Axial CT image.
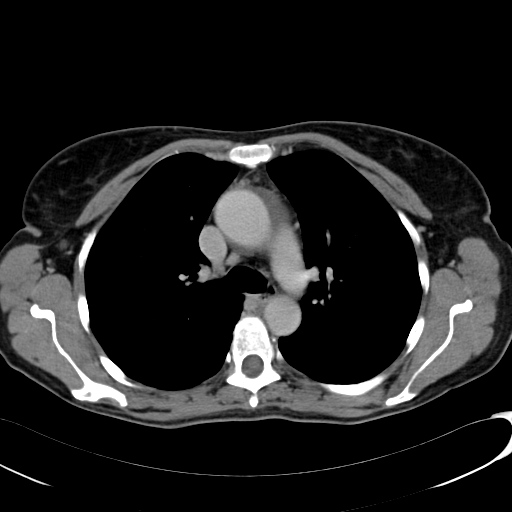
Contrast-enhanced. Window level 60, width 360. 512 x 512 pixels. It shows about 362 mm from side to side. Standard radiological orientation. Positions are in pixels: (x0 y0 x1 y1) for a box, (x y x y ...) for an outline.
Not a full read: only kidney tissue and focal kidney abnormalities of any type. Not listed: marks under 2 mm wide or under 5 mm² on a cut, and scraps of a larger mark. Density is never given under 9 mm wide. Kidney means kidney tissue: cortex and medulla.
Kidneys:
No kidney is on this slice, which lies about 14 cm above the level of the kidneys.